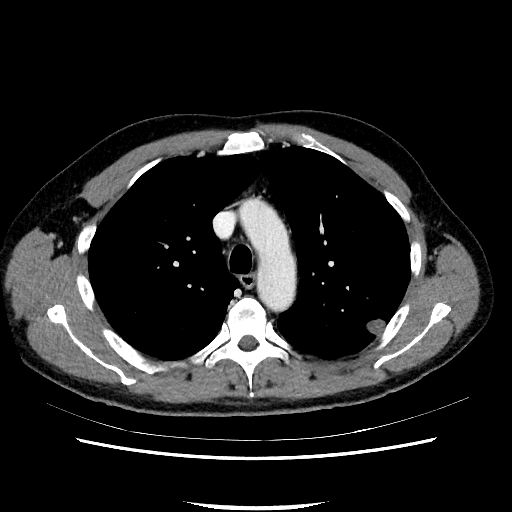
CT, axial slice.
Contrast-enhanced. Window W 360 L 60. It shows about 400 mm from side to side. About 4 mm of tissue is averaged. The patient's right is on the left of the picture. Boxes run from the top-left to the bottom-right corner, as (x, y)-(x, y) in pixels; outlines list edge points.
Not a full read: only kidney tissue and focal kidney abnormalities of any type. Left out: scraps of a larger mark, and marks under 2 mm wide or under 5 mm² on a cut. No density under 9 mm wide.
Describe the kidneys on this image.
No kidney is on this slice, which lies about 19 cm above the level of the kidneys.